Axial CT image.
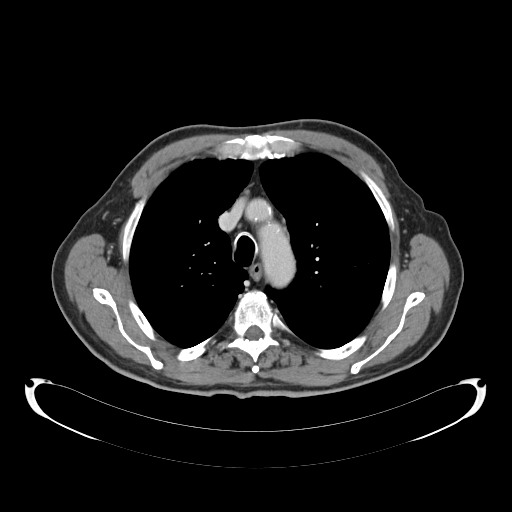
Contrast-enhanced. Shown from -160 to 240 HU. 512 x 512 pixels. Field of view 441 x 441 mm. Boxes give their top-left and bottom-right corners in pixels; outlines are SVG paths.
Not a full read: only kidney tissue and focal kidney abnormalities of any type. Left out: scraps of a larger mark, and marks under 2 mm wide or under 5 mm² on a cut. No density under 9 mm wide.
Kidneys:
The slice lies above the level of the kidneys, by about 20 cm; no kidney tissue is cut.